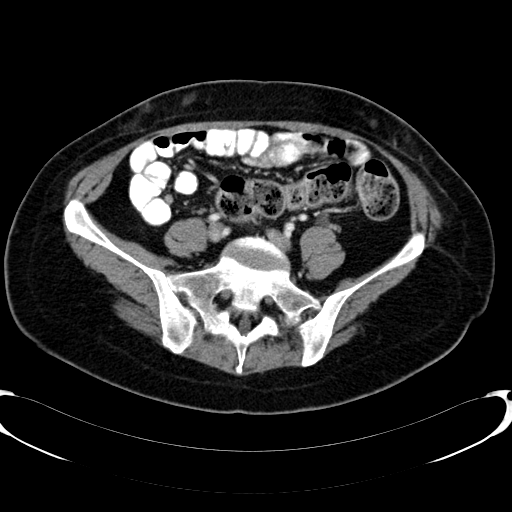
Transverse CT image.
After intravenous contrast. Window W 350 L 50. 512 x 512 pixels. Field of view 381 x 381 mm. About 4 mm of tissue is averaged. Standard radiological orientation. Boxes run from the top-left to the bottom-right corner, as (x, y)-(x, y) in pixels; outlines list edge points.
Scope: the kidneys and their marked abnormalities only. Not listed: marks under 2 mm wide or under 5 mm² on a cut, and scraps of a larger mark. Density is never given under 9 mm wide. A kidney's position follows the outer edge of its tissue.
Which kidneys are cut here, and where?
The slice lies below the level of the kidneys, by roughly 6 cm; no kidney tissue is cut.
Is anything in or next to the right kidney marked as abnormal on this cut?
No.
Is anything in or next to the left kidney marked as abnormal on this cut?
No.